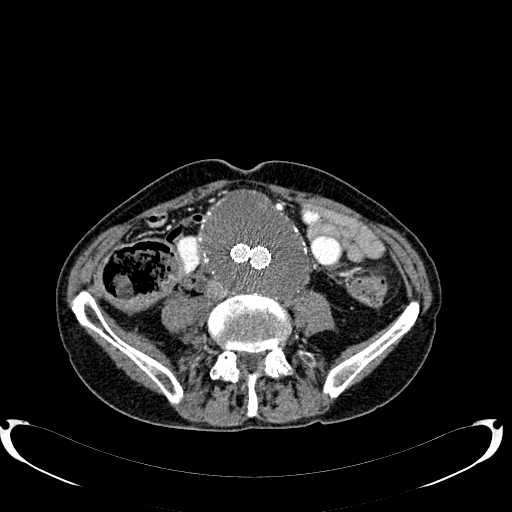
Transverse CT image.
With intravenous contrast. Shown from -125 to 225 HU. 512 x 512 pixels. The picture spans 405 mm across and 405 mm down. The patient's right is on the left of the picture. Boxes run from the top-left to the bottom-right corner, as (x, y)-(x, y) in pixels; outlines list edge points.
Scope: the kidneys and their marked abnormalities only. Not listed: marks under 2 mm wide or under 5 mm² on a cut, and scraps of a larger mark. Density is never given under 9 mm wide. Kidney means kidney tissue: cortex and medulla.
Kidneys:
No kidney is on this slice, which lies less than 3 cm below the level of the kidney.